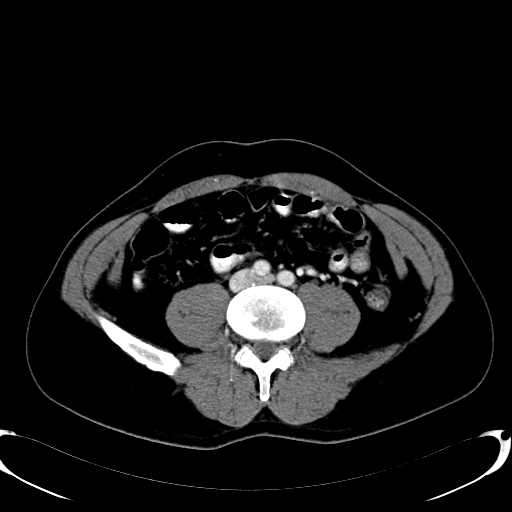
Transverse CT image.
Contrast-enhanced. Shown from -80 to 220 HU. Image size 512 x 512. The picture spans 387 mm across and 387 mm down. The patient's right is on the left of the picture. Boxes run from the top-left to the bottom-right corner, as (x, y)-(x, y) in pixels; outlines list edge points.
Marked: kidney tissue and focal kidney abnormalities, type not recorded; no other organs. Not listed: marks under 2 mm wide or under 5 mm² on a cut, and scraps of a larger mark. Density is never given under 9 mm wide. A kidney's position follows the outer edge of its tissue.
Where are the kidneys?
The slice lies below the level of the kidney, by roughly 7 cm; no kidney tissue is cut.
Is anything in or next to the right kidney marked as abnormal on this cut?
No.
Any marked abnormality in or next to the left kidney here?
No.